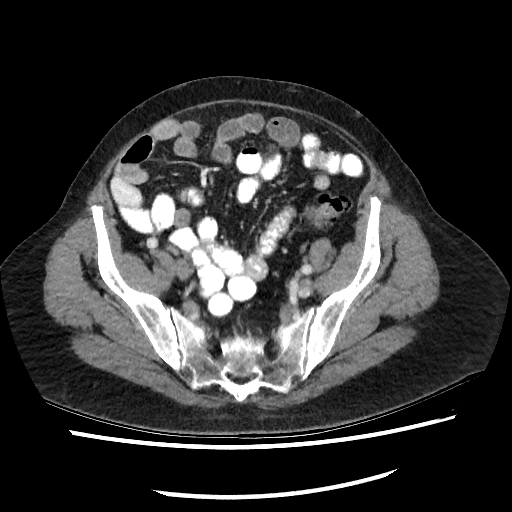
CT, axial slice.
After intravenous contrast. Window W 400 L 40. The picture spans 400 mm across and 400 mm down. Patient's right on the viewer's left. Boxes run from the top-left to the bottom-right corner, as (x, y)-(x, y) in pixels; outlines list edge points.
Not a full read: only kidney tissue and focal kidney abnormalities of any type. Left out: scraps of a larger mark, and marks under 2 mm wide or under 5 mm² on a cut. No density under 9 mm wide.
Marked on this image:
The slice lies below the level of the kidneys, by roughly 7 cm; no kidney tissue is cut.